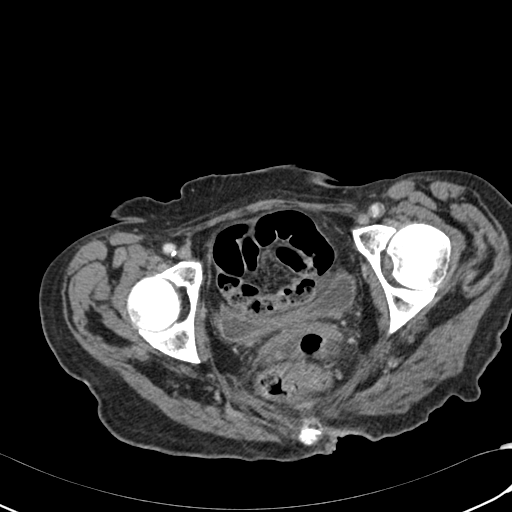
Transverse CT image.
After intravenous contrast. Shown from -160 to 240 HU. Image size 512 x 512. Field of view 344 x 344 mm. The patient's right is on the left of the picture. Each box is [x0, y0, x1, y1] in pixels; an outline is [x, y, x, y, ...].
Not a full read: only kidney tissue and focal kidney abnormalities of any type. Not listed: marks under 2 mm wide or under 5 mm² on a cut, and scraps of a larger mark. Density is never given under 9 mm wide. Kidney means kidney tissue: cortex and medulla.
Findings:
No kidney is on this slice, which lies about 15 cm below the level of the kidneys.